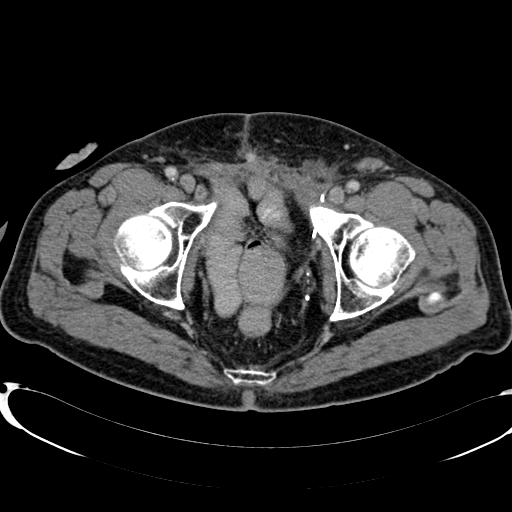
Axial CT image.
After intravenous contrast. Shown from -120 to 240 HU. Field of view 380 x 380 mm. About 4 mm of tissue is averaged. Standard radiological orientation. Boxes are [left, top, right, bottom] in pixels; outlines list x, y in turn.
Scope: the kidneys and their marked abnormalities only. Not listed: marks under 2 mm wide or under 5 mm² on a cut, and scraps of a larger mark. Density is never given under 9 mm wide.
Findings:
This slice is about 14 cm below the level of the kidney and shows no kidney.